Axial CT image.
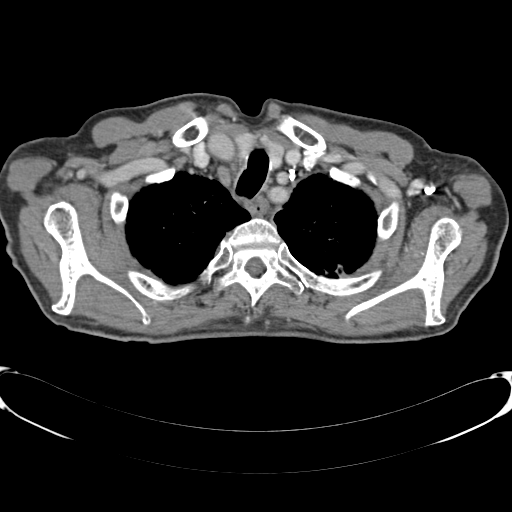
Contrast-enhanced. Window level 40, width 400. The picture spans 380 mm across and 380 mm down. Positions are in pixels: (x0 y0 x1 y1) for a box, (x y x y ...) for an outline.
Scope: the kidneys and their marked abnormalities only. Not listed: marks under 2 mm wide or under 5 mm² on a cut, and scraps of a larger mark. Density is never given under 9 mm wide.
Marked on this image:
The slice lies above the level of the kidneys, by about 24 cm; no kidney tissue is cut.